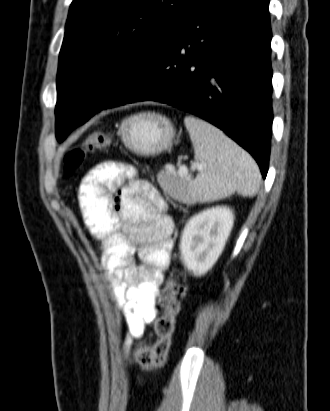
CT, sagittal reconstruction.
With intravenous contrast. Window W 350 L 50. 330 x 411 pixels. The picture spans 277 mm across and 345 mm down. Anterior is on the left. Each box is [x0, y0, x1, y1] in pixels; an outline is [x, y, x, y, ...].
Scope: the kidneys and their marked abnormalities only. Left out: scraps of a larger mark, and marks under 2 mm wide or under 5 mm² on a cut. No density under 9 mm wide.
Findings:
The left renal parenchyma is at [178, 205, 236, 278].
The left kidney shows no marked lesion here.